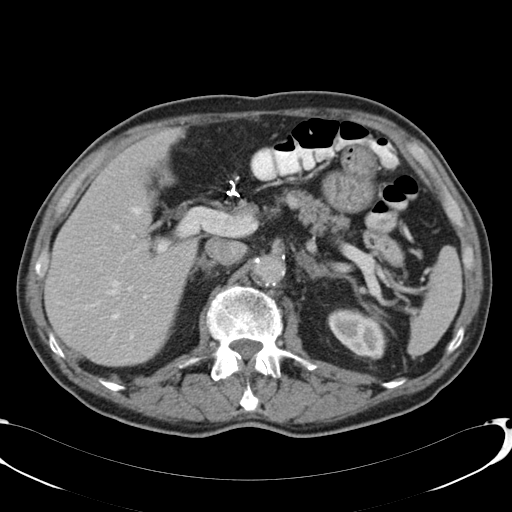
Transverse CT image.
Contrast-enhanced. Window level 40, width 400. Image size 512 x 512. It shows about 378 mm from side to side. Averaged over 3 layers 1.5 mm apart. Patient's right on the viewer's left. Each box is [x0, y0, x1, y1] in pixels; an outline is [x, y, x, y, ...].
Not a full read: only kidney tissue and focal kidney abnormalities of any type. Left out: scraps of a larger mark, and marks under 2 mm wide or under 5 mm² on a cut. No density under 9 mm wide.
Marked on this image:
The right kidney ends at about this level. Left kidney tissue: [326, 308, 388, 361]; the slice crosses its upper pole.
No lesion is recorded in the left kidney on this cut.